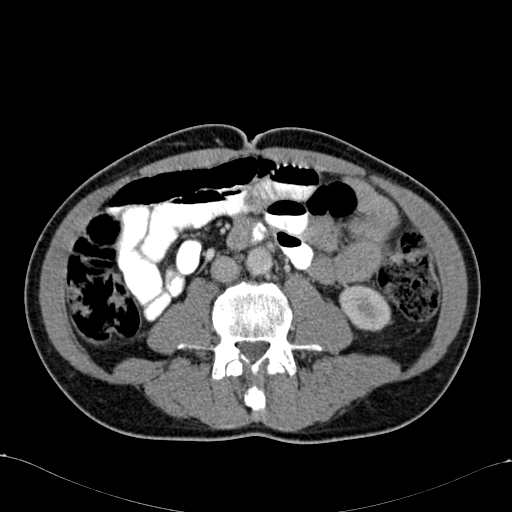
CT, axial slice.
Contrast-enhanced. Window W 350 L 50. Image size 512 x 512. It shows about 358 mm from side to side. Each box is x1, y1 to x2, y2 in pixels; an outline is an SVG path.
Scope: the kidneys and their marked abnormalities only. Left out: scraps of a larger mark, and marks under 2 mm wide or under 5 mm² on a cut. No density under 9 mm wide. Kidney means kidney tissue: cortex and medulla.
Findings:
No right kidney on this image. The left renal parenchyma is at x1=338 y1=284 x2=392 y2=334, at the level of its lower third.
The left kidney shows no marked abnormality here.